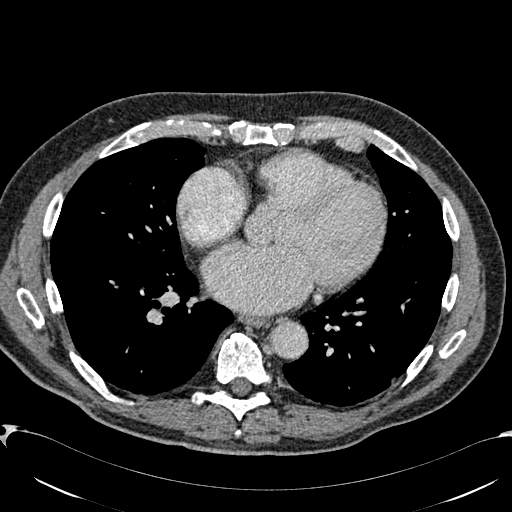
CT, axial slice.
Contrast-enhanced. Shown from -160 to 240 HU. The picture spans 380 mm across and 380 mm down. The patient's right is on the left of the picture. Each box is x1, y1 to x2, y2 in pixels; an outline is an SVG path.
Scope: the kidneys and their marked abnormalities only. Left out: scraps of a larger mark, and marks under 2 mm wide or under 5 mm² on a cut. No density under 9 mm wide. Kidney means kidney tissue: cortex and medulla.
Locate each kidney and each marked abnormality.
No kidney is on this slice, which lies roughly 12 cm above the level of the kidney.